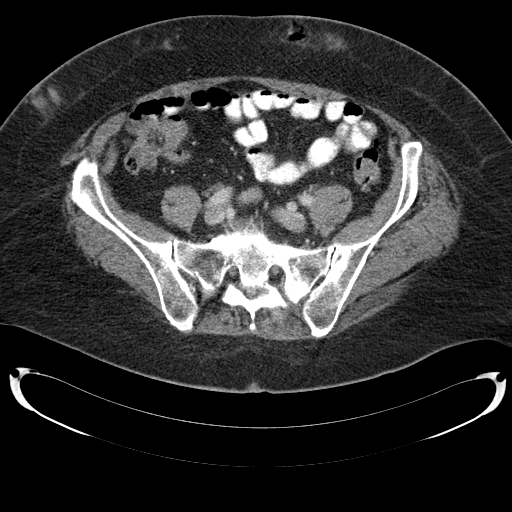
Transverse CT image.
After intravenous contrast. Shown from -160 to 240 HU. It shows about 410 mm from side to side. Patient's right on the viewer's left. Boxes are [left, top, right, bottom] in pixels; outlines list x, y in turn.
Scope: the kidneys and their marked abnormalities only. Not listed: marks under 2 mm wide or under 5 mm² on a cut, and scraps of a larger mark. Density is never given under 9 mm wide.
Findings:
No kidney is on this slice, which lies roughly 5 cm below the level of the kidney.